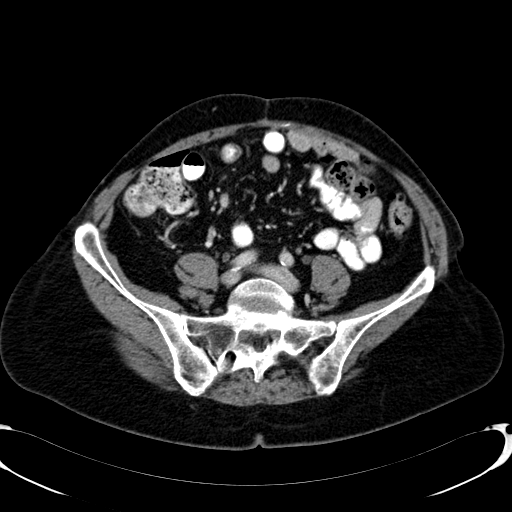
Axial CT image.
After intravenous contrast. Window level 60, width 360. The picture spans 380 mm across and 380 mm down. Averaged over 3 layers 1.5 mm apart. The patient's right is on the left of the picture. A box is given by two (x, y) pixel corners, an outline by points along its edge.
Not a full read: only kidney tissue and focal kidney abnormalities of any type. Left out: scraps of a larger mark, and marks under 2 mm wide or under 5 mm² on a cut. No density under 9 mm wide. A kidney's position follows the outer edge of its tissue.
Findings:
This slice is about 5 cm below the level of the kidneys and shows no kidney.